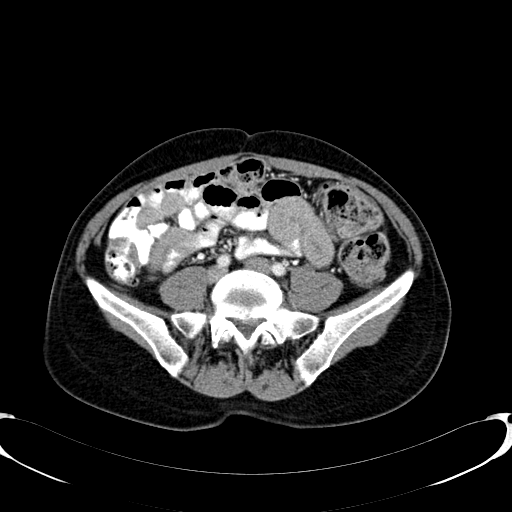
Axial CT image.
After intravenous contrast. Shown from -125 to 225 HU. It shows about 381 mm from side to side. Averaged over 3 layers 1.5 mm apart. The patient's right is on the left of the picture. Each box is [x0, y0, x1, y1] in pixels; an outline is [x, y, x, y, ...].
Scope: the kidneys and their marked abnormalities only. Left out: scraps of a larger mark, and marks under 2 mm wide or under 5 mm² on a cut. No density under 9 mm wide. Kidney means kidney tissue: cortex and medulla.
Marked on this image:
This slice is roughly 6 cm below the level of the kidneys and shows no kidney.